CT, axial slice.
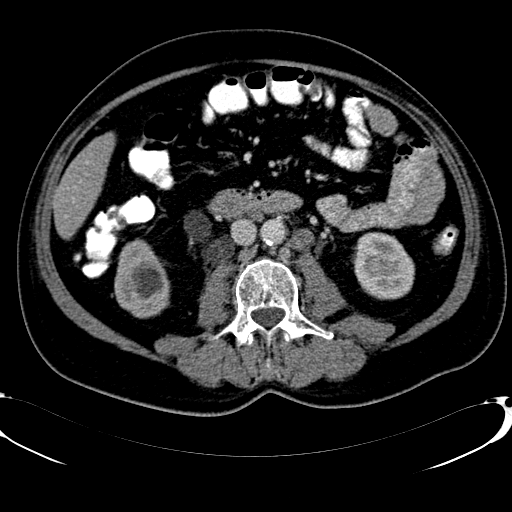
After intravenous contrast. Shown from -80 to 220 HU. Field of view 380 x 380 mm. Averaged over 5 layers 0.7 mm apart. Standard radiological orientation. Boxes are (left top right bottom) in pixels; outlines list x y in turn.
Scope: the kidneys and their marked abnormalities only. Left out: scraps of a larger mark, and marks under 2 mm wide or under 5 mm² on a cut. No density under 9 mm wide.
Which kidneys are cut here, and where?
Right kidney tissue: (113 238 172 319), cut through its lower pole. Left kidney (352 231 418 302), at the level of its lower pole.
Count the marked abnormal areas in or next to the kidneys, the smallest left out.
None.
No focal abnormality is marked in either kidney on this image.